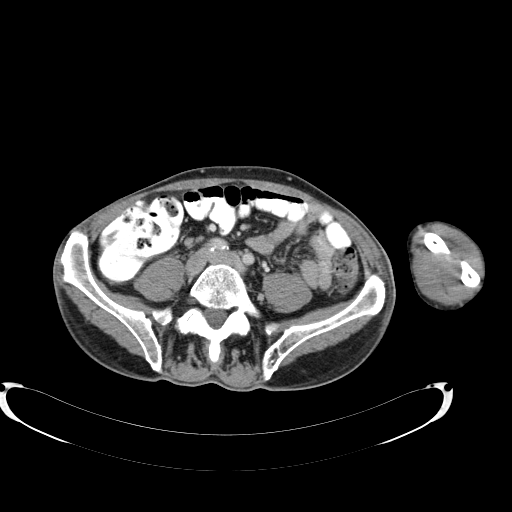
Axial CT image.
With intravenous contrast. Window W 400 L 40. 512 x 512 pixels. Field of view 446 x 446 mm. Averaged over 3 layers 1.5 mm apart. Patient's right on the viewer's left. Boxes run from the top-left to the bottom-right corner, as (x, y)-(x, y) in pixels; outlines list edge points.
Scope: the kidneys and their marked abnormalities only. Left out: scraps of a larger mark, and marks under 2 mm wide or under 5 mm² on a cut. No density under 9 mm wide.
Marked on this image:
No kidney is on this slice, which lies about 4 cm below the level of the kidneys.